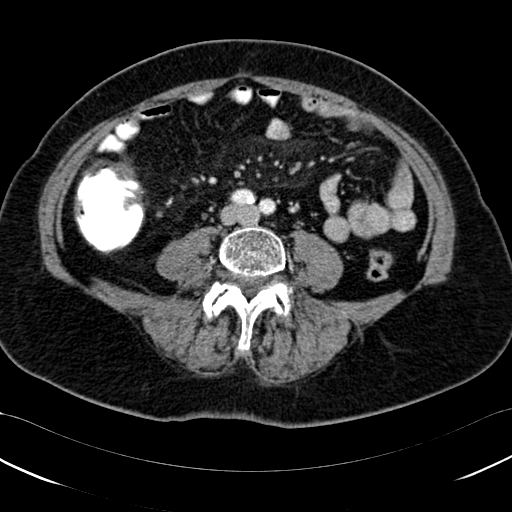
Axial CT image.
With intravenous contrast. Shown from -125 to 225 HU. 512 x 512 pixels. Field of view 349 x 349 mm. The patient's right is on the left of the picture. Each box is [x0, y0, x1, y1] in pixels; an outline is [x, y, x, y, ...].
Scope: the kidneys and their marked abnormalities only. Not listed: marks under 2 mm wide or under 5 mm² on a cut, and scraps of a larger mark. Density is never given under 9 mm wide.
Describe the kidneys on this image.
No kidney is on this slice, which lies less than 3 cm below the level of the kidneys.